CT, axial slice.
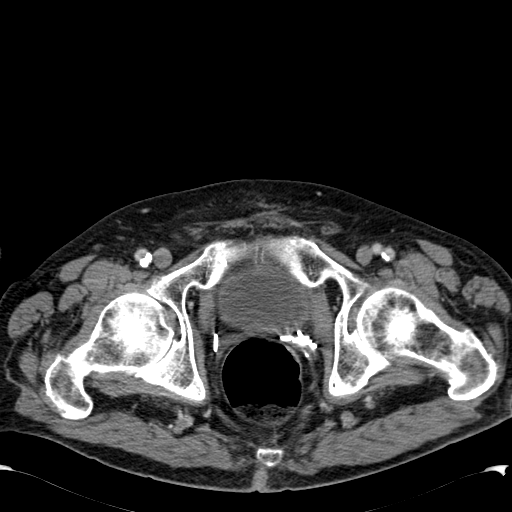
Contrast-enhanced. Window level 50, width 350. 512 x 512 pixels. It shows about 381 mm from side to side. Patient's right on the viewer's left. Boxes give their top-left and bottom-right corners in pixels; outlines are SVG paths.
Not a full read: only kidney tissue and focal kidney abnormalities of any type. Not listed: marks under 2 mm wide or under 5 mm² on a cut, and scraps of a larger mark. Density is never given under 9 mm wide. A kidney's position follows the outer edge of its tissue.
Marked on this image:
No kidney is on this slice, which lies roughly 20 cm below the level of the kidneys.